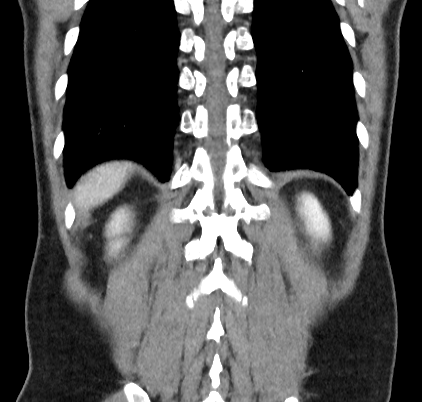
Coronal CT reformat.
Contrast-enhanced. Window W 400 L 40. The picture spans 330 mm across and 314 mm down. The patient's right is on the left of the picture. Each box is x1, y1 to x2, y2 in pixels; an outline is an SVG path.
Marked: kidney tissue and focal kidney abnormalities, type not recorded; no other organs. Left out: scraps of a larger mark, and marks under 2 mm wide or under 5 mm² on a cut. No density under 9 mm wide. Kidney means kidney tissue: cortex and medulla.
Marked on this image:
The right renal parenchyma is at x1=105 y1=207 x2=137 y2=255. Left kidney tissue: x1=296 y1=191 x2=333 y2=244.
No focal abnormality is recorded in either kidney on this cut.